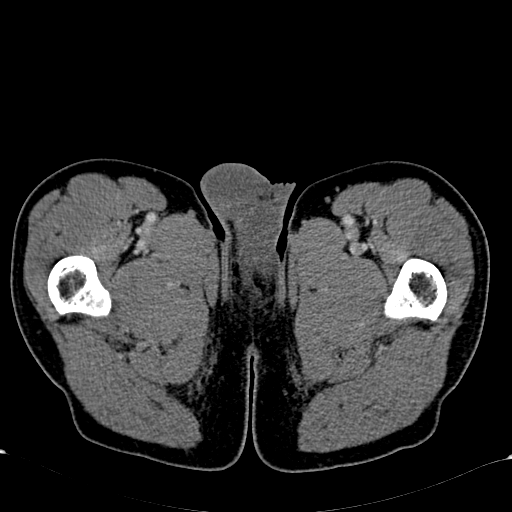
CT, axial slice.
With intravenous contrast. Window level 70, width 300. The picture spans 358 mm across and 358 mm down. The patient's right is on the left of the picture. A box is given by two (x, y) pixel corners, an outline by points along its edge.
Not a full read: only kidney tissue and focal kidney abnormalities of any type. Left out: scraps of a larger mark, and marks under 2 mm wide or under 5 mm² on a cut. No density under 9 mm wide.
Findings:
No kidney is on this slice, which lies roughly 26 cm below the level of the kidney.